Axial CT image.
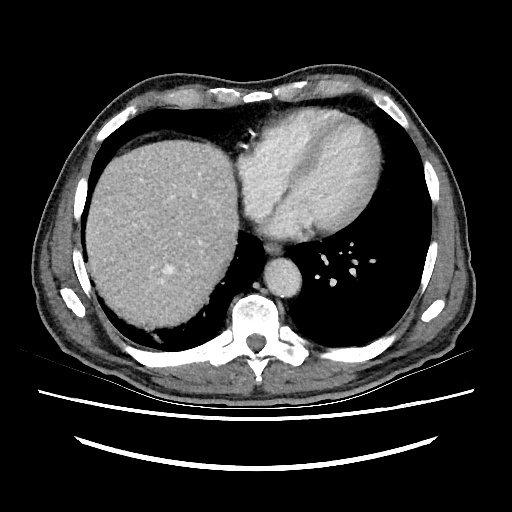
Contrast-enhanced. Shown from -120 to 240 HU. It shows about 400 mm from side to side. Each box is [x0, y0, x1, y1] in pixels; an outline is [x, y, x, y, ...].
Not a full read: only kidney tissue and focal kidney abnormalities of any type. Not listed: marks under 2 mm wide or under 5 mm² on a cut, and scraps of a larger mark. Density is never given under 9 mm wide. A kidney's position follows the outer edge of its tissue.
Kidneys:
The slice lies above the level of the kidneys, by about 7 cm; no kidney tissue is cut.